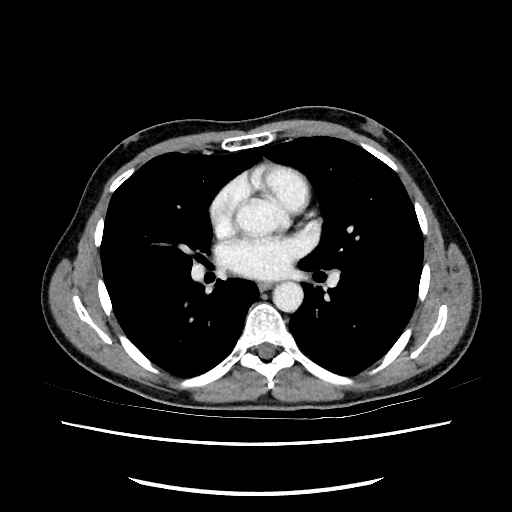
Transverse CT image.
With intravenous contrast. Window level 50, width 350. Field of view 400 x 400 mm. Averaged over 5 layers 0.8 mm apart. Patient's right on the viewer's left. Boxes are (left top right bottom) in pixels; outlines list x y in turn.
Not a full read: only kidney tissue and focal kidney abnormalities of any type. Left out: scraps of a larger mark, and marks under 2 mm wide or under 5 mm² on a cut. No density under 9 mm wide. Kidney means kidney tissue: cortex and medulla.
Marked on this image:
This slice is about 14 cm above the level of the kidneys and shows no kidney.